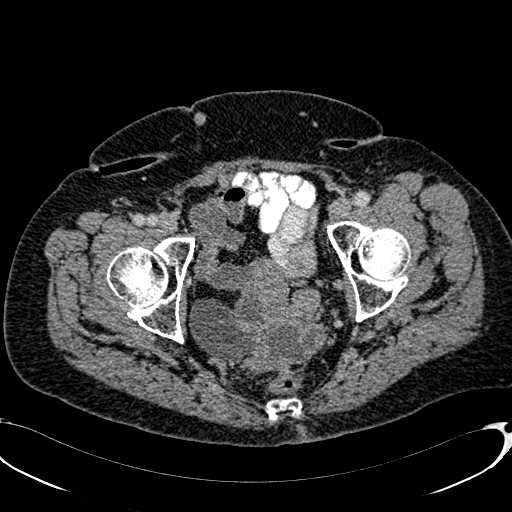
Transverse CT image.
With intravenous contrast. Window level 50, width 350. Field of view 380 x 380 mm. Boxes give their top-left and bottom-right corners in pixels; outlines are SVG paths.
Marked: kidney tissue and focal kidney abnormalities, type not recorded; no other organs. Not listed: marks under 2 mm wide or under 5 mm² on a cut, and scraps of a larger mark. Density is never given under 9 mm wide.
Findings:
This slice is about 11 cm below the level of the kidneys and shows no kidney.